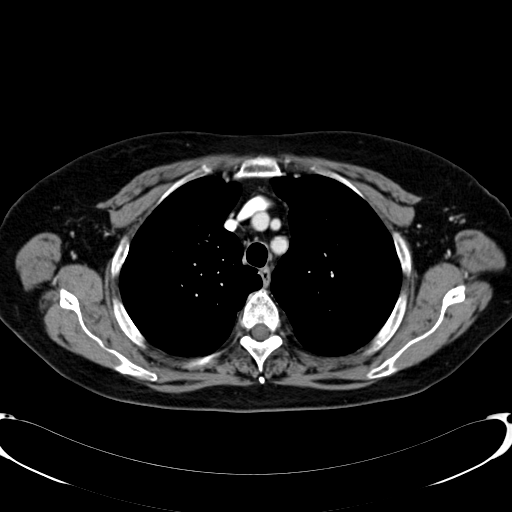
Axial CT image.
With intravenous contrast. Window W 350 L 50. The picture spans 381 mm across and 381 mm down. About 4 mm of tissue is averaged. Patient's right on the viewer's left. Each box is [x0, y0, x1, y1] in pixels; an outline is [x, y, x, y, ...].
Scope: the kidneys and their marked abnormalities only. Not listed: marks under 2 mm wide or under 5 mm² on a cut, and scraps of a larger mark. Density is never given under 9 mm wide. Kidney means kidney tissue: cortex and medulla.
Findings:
This slice is about 21 cm above the level of the kidney and shows no kidney.